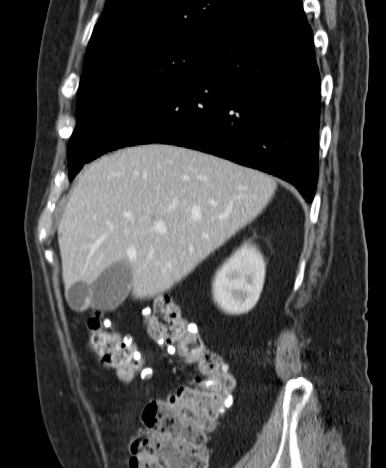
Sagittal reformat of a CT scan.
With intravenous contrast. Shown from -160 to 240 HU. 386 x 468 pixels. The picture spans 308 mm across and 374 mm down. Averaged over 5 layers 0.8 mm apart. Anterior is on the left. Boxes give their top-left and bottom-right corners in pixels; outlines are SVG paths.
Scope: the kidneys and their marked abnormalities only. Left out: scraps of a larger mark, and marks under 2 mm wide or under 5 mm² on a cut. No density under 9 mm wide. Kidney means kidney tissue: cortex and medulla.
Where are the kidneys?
Right kidney tissue: x1=211 y1=240 x2=267 y2=316.
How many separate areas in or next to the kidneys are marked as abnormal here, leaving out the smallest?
None to list on this cut.